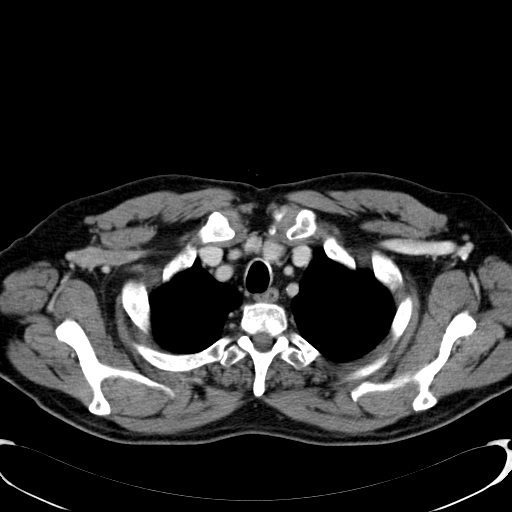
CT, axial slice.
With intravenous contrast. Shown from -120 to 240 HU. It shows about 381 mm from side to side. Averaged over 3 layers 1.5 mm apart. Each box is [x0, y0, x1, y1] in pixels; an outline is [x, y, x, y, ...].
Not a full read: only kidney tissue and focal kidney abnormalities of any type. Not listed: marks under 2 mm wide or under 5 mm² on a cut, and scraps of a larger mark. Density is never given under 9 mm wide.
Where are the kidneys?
This slice is roughly 27 cm above the level of the kidneys and shows no kidney.
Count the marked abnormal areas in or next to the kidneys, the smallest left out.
None.